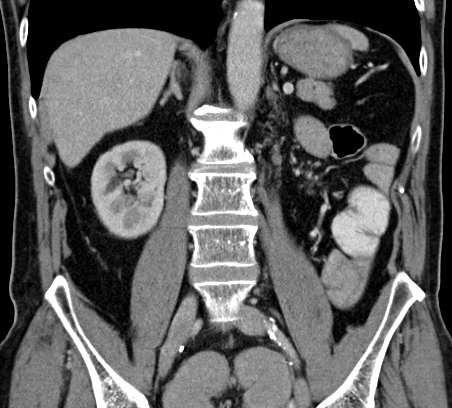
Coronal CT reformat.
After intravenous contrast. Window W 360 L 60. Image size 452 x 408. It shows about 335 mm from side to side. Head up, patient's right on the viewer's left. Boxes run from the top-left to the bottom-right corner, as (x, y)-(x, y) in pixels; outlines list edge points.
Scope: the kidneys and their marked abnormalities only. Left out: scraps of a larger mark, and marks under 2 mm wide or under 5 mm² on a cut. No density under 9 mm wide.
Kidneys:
Right kidney (89, 138)-(168, 240). The left kidney is absent.
Focal abnormality of the right kidney, at (103, 191)-(109, 196); smaller than 5 mm in this plane. Focal abnormality of the right kidney, lateral part, 1.1 x 0.8 cm, at (105, 178)-(121, 192).